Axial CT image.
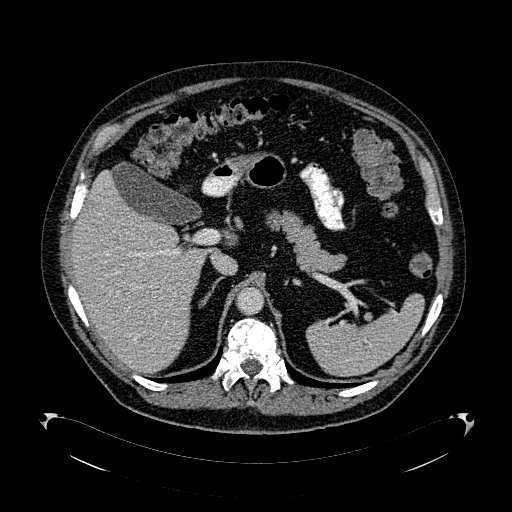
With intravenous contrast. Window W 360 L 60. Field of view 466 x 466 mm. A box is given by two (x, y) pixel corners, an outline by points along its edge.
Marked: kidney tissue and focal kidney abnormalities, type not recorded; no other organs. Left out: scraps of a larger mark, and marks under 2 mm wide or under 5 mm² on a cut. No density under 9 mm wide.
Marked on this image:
No kidney is on this slice, which lies about 3 cm above the level of the kidneys.